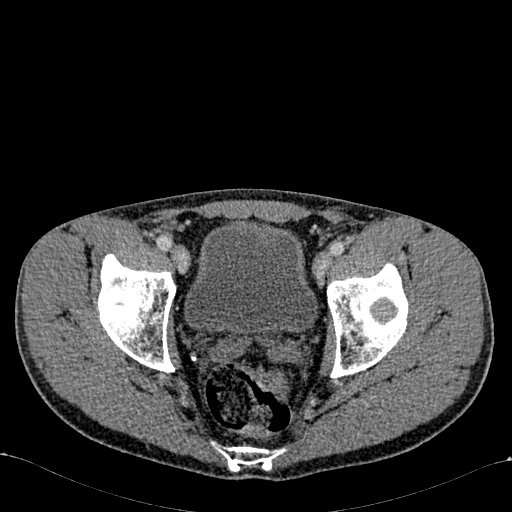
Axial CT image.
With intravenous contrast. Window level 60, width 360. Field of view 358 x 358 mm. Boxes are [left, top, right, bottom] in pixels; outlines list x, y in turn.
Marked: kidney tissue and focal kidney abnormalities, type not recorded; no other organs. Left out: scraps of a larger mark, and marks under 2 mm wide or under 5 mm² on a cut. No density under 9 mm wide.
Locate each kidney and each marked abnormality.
This slice is about 15 cm below the level of the kidney and shows no kidney.